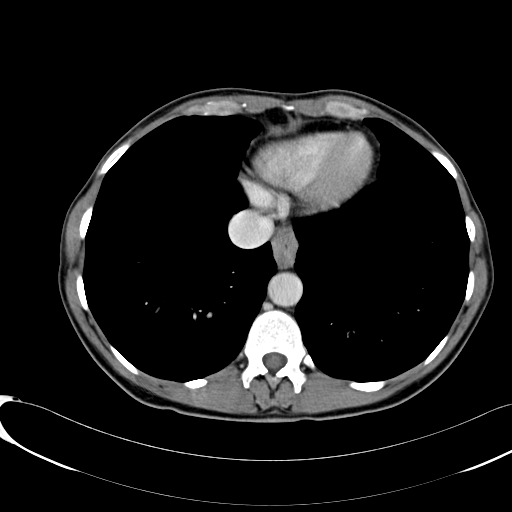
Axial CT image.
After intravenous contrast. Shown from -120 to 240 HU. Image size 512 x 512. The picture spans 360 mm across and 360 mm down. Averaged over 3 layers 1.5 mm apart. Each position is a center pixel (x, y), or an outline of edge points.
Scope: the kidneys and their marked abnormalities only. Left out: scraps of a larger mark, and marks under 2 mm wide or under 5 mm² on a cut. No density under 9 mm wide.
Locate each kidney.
The slice lies above the level of the kidneys, by roughly 3 cm; no kidney tissue is cut.
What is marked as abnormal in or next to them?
None.